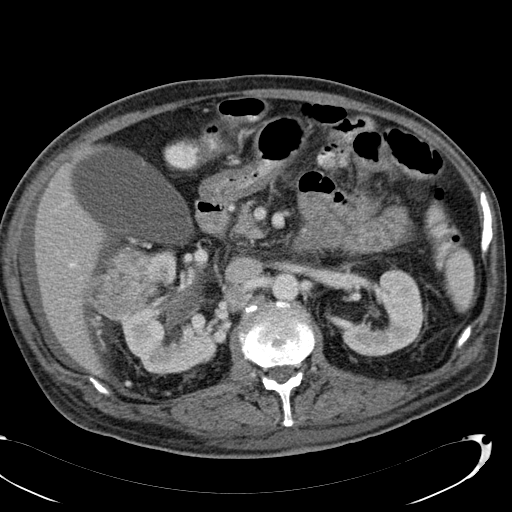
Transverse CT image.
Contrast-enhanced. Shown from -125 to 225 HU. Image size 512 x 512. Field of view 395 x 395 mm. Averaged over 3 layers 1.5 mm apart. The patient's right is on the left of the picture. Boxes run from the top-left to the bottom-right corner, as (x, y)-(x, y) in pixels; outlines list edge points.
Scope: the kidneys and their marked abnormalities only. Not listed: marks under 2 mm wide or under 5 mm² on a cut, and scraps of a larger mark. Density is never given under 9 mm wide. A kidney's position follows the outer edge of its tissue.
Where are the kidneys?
Right kidney tissue: in two parts, outline (148, 297) (151, 300) (159, 301) (158, 306) (160, 312) (157, 316) (157, 318) (164, 331) (164, 341) (168, 346) (182, 343) (185, 342) (191, 336) (207, 333) (210, 335) (215, 343) (214, 355) (208, 361) (201, 363) (192, 369) (184, 371) (182, 373) (158, 374) (150, 372) (146, 369) (143, 363) (132, 353) (128, 346) (126, 337) (119, 324) (121, 323) (120, 321) (125, 321) (140, 313) and outline (163, 251) (172, 252) (175, 257) (175, 280) (172, 283) (161, 283) (155, 286) (154, 284) (151, 287) (153, 271) (145, 255) (153, 256) (156, 253). The left renal parenchyma is at (336, 268)-(425, 358), at the level of its interpolar region.
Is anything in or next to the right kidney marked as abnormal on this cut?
Yes. The right kidney has an abnormality of 59 mm, anterolateral part, outline (121, 248) (136, 248) (145, 255) (153, 270) (152, 285) (148, 294) (147, 302) (141, 313) (126, 321) (111, 321) (92, 307) (87, 297) (86, 288) (90, 284) (90, 281) (94, 276) (108, 271) (108, 266) (115, 256) (117, 250); attenuation near 70 HU, hypodense to the adjacent parenchyma (100 HU).
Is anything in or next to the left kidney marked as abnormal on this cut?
No. No focal abnormality is marked in the left kidney on this image.